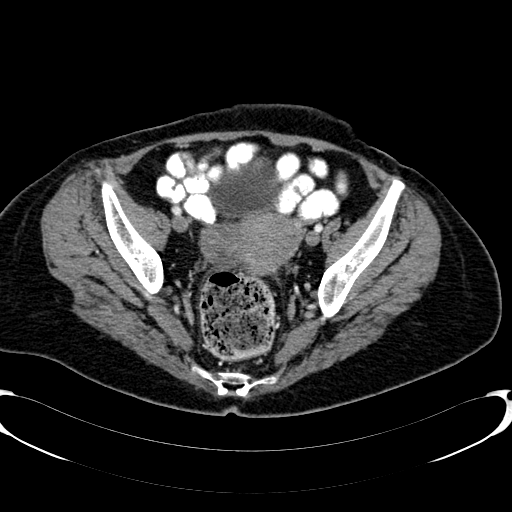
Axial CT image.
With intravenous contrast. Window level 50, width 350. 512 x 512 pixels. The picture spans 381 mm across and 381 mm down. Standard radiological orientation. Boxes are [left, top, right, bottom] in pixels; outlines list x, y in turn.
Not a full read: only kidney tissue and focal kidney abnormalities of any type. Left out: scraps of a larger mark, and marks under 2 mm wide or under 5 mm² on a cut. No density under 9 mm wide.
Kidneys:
This slice is roughly 11 cm below the level of the kidneys and shows no kidney.